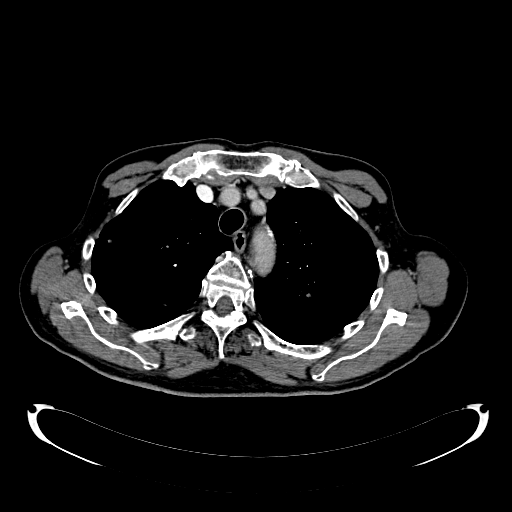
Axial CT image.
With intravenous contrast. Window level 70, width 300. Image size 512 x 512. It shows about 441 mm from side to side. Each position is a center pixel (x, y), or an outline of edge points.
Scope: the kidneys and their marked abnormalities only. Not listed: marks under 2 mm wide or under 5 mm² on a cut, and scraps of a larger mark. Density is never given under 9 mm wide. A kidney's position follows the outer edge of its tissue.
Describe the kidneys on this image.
No kidney is on this slice, which lies about 21 cm above the level of the kidneys.